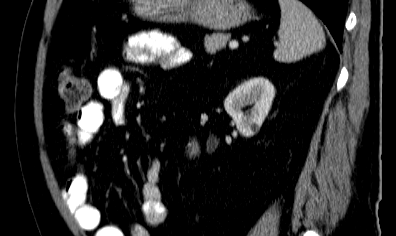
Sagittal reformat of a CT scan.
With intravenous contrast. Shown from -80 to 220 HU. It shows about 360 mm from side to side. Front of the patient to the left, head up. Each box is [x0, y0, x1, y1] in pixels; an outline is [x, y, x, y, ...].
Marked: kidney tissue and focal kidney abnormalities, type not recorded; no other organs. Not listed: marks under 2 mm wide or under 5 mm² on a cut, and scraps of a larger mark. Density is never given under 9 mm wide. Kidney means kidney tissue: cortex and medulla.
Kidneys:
Left kidney tissue: in two parts, [187, 140, 201, 155] and outline [253, 77, 264, 77, 269, 79, 274, 84, 276, 93, 271, 102, 270, 109, 268, 110, 268, 113, 265, 116, 260, 127, 254, 123, 250, 126, 251, 129, 255, 134, 252, 136, 244, 136, 239, 132, 235, 121, 228, 114, 224, 103, 226, 98, 233, 90].
| Finding | Site and notes | Size | Density | Location |
|---|---|---|---|---|
| lesion, left kidney | - | 9 mm | - | [249, 122, 259, 133] |